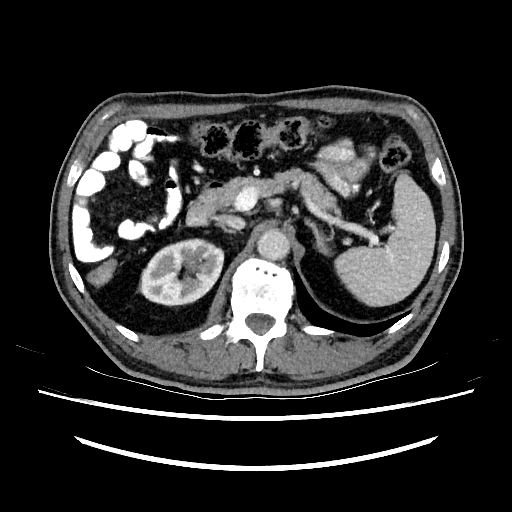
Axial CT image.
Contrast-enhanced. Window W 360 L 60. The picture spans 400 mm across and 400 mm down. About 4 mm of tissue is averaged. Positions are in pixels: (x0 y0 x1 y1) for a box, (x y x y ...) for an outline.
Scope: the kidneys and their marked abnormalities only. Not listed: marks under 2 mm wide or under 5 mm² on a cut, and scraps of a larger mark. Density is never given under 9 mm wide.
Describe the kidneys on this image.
Right kidney tissue: outline (185 239 207 240 223 250 224 263 221 275 215 286 197 302 189 303 183 306 168 307 150 302 143 298 140 291 140 279 141 274 149 260 165 247), at the level of its upper pole. No left kidney on this image.
No lesion is recorded in the right kidney on this cut.